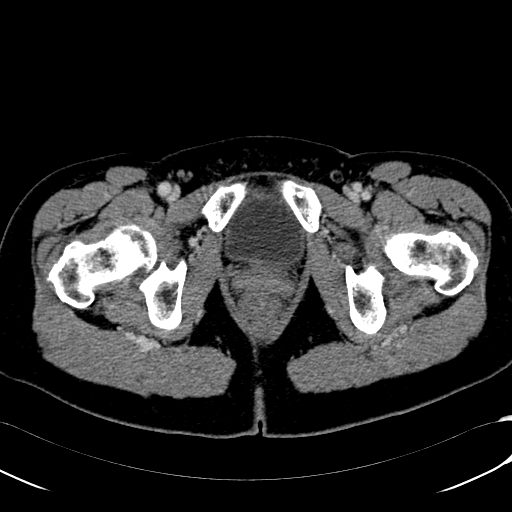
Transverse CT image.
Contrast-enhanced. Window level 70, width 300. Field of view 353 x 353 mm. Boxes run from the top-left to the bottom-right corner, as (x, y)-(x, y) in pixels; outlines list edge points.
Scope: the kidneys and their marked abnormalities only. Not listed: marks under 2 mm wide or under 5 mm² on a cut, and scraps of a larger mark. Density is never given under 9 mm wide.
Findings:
The slice lies below the level of the kidneys, by about 19 cm; no kidney tissue is cut.